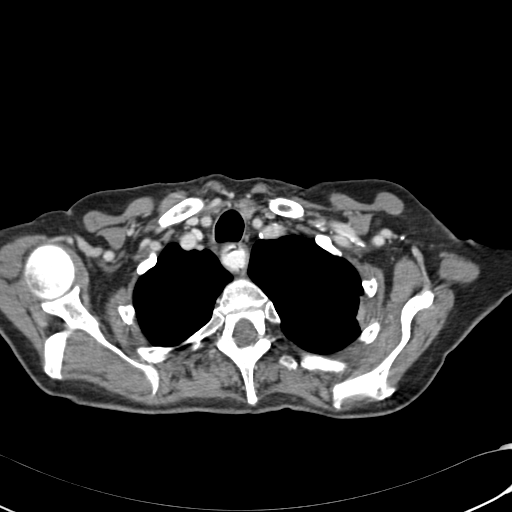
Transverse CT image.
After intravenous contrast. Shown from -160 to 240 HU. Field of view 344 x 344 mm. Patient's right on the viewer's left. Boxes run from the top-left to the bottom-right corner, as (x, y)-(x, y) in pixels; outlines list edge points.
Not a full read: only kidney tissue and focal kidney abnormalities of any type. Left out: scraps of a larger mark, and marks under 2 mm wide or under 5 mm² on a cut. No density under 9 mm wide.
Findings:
The slice lies above the level of the kidneys, by about 21 cm; no kidney tissue is cut.